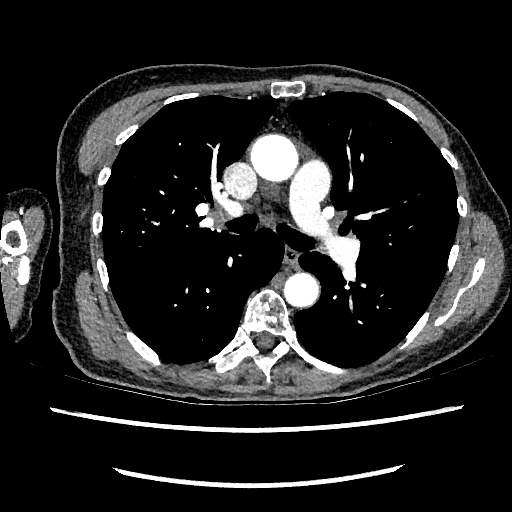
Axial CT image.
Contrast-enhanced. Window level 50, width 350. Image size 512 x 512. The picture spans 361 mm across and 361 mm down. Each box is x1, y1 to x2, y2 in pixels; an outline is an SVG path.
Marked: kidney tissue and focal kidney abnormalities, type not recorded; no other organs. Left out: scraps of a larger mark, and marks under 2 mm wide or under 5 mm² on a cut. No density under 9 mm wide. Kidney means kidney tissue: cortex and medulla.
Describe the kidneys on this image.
No kidney is on this slice, which lies about 12 cm above the level of the kidneys.